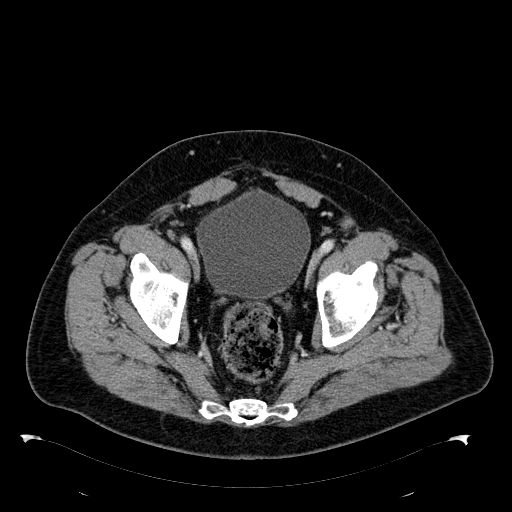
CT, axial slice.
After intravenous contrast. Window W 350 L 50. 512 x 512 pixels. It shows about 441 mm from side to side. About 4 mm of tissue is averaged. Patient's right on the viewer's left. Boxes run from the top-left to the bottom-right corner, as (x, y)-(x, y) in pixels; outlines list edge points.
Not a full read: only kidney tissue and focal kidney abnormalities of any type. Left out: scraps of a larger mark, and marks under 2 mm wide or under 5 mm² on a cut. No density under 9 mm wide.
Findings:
This slice is roughly 15 cm below the level of the kidneys and shows no kidney.